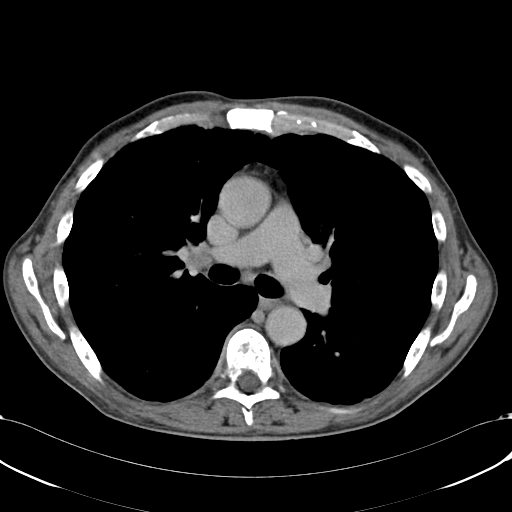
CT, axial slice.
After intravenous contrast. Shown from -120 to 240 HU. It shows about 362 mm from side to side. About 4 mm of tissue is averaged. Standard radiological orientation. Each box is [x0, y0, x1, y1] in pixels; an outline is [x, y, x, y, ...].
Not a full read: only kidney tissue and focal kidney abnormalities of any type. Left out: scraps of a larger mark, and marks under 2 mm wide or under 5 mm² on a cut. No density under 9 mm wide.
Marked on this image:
No kidney is on this slice, which lies about 16 cm above the level of the kidneys.